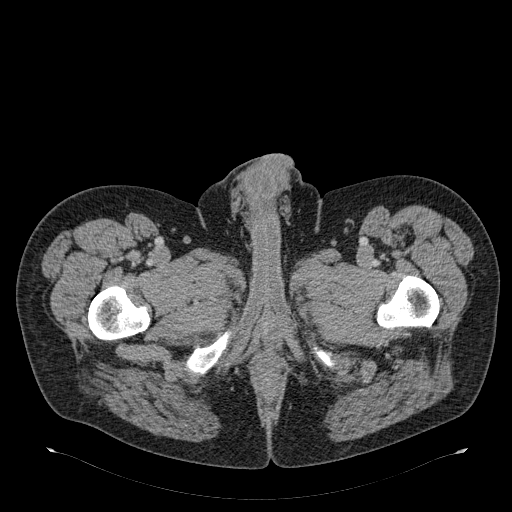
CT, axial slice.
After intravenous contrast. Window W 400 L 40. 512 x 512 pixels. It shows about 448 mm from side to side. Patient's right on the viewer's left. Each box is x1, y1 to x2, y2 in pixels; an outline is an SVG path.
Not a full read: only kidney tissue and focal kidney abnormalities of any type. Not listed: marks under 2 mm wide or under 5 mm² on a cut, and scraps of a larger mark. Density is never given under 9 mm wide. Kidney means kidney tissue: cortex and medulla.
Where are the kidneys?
The slice lies below the level of the kidneys, by about 28 cm; no kidney tissue is cut.
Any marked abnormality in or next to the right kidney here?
No.
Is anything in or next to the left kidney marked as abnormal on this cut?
No.